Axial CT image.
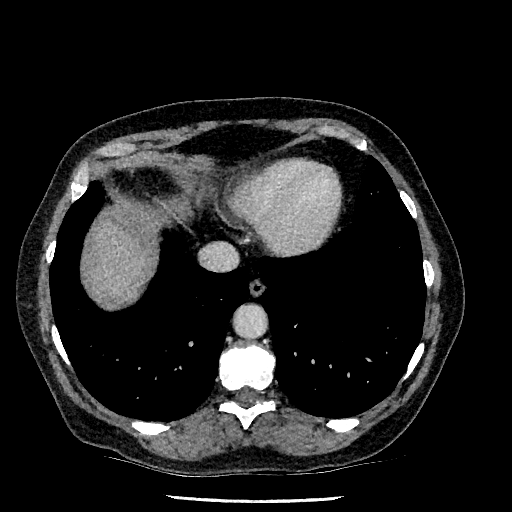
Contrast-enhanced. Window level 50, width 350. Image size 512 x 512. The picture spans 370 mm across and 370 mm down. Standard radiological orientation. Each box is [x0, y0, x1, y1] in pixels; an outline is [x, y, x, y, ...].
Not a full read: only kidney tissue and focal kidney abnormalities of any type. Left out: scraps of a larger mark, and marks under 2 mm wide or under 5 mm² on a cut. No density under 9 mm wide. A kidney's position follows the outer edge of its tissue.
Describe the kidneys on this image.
This slice is roughly 6 cm above the level of the kidneys and shows no kidney.